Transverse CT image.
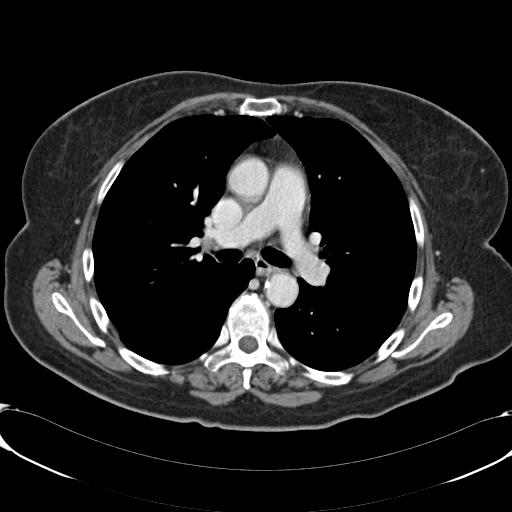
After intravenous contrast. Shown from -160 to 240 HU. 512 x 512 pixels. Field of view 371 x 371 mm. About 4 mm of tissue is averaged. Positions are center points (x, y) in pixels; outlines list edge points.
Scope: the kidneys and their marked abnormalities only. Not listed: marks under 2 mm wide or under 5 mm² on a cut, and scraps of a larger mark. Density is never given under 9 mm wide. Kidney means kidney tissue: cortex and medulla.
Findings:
The slice lies above the level of the kidneys, by about 13 cm; no kidney tissue is cut.